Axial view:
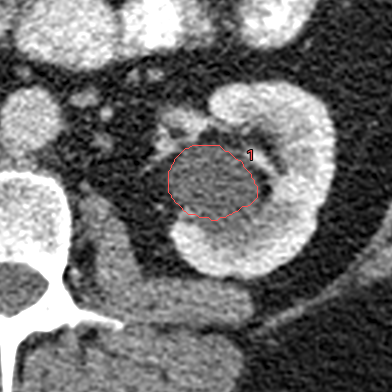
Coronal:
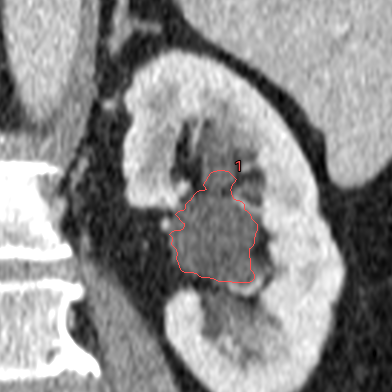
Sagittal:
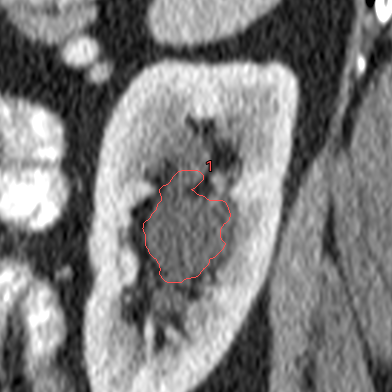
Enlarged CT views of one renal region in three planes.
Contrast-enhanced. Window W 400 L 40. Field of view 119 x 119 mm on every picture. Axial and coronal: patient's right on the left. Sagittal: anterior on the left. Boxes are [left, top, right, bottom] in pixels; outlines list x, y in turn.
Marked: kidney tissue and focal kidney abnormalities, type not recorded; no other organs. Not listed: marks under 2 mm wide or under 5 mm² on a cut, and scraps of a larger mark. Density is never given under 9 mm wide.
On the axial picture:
Left kidney tissue: outline [231, 84, 289, 84, 292, 87, 298, 87, 319, 99, 319, 102, 327, 110, 328, 117, 333, 119, 333, 129, 336, 134, 336, 144, 333, 149, 333, 181, 328, 184, 328, 191, 316, 213, 316, 227, 310, 241, 302, 247, 296, 258, 286, 265, 281, 265, 261, 276, 255, 276, 250, 279, 239, 279, 231, 274, 213, 276, 194, 268, 188, 262, 185, 262, 184, 255, 174, 245, 170, 244, 168, 232, 171, 225, 186, 217, 192, 222, 200, 222, 221, 231, 245, 225, 261, 212, 273, 194, 273, 177, 277, 176, 282, 170, 282, 159, 276, 149, 276, 141, 273, 137, 258, 124, 234, 124, 228, 121, 219, 121, 210, 112, 210, 97, 213, 93]; the slice crosses its mid portion.
1. Marked area at the sinus of the left kidney, lesion or part of the collecting system, not told apart; mean about 10 HU, close to water in density.
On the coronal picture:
Left kidney tissue: outline [169, 49, 187, 49, 207, 58, 219, 60, 239, 77, 246, 79, 259, 96, 266, 99, 276, 110, 296, 140, 296, 144, 303, 157, 310, 164, 316, 181, 319, 214, 339, 252, 343, 275, 341, 290, 333, 309, 332, 323, 316, 364, 294, 391, 210, 391, 201, 379, 191, 372, 184, 358, 170, 343, 165, 326, 165, 307, 172, 297, 182, 291, 192, 292, 200, 298, 212, 324, 214, 324, 225, 316, 245, 319, 261, 316, 264, 313, 264, 293, 277, 272, 277, 260, 273, 251, 273, 235, 263, 215, 263, 195, 261, 189, 264, 180, 256, 166, 255, 156, 247, 148, 211, 147, 209, 142, 210, 126, 203, 120, 189, 120, 179, 139, 175, 164, 172, 169, 172, 176, 175, 181, 175, 200, 167, 207, 147, 208, 138, 208, 129, 202, 126, 196, 124, 179, 124, 139, 127, 130, 132, 125, 132, 115, 127, 108, 127, 93, 132, 87, 138, 72, 150, 61].
1. Marked area at the sinus of the left kidney.
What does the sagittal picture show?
Left kidney [81, 55, 303, 391].
1. Area marked in the left renal sinus.
The marked area at [168, 145, 258, 221] (axial), [169, 170, 258, 283] (coronal) and [142, 170, 231, 283] (sagittal) is one and the same: left renal sinus.